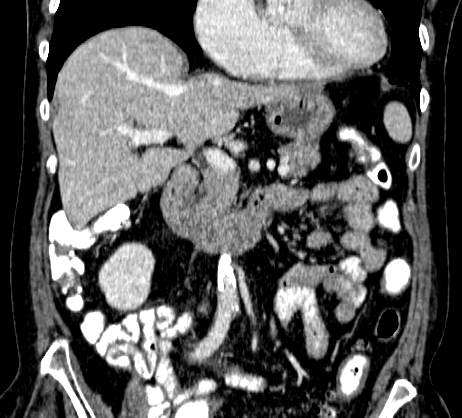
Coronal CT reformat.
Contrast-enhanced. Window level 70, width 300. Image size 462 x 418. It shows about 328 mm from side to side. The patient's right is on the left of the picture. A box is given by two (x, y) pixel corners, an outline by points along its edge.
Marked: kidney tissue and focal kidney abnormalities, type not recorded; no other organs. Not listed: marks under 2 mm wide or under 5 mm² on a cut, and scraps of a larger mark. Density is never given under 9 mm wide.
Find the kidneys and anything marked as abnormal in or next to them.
Right kidney tissue: (99, 241)-(157, 310). No left kidney on this image.
The right kidney shows no marked focal lesion here.